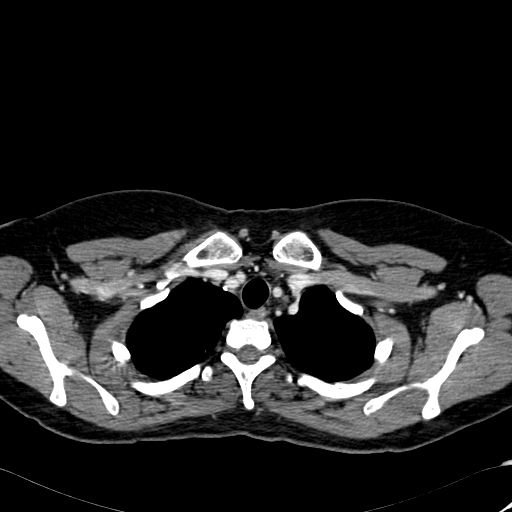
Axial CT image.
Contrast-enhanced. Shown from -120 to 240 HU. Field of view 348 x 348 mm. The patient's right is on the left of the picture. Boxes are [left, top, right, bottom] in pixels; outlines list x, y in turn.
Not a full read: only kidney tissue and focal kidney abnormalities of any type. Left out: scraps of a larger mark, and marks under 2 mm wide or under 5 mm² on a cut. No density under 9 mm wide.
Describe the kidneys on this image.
No kidney is on this slice, which lies roughly 23 cm above the level of the kidneys.